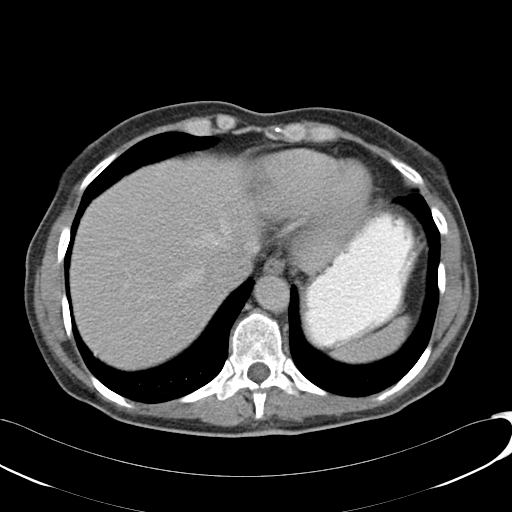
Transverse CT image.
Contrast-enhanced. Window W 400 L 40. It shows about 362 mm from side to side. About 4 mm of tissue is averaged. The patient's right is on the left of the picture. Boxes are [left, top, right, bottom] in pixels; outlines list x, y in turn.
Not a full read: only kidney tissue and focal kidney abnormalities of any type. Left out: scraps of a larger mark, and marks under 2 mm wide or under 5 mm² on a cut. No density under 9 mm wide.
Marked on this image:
This slice is less than 3 cm above the level of the kidneys and shows no kidney.